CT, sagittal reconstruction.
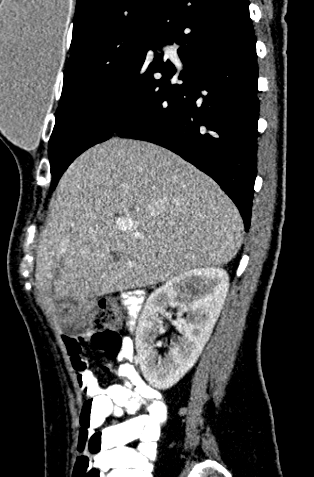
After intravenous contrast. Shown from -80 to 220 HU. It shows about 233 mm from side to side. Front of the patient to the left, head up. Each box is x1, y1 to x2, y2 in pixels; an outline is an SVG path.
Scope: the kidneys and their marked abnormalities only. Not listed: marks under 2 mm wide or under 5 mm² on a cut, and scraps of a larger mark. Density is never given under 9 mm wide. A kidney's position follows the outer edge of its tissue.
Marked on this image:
Right kidney tissue: outline M199 267H214L225 270L229 277V287L227 294L223 301L222 309L218 316L217 323L214 326L211 335L208 338L206 345L198 358V361L176 384L170 388L162 390L145 378L141 371L138 361V353L135 345L138 318L141 314V311L144 307L146 300L157 287L177 274Z.
[{"finding": "abnormality", "kidney": "right", "size": "19 by 15 mm", "density": "average density 55 HU, lower than the kidney tissue beside it (about 115 HU)", "location": "x1=182 y1=274 x2=200 y2=302"}]